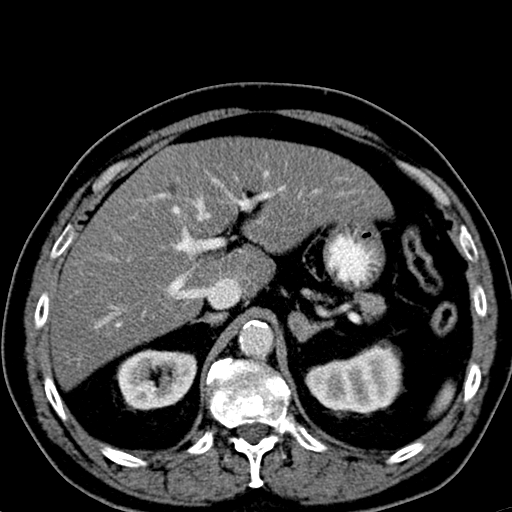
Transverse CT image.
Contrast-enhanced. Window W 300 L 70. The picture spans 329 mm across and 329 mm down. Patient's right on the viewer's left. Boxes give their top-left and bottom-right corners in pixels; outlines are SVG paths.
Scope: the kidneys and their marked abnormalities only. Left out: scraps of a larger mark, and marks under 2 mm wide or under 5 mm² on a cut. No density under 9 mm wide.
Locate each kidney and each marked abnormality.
Right kidney tissue: outline M144 351L183 353L193 357L196 364V373L192 380V384L187 393L186 392L176 403L163 407L140 409L135 408L124 398L117 381V373L119 368L122 362L127 358L134 354Z, at the level of its upper pole. Left kidney tissue: outline M377 345L383 350H386L391 346L394 347L397 351L401 364L400 389L394 402L389 405V407L378 408L374 411H370L369 413H363L360 411H350L347 409H334L315 397L308 389L306 378L310 370L311 371L312 369L321 368L334 362L341 363L355 359L356 356L362 354L366 349Z; the slice crosses its upper pole.
[{"finding": "focal abnormality", "kidney": "left", "site": "anterolateral part", "size": "8 x 6 mm", "location": "x1=377 y1=339 x2=392 y2=351"}]
The right kidney shows no marked focal abnormality here.